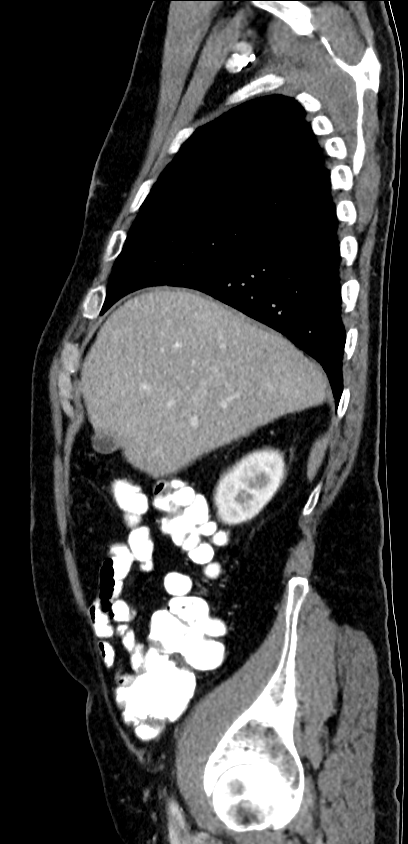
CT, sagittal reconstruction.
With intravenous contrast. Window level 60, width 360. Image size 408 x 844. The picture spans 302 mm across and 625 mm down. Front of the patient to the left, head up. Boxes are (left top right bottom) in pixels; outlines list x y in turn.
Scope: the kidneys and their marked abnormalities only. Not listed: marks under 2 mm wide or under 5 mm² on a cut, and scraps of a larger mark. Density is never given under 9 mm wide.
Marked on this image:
Right kidney (212 448 287 527).
No focal abnormality is recorded in the right kidney on this cut.